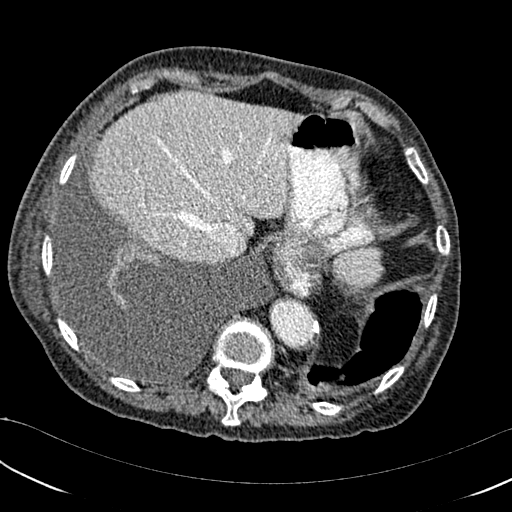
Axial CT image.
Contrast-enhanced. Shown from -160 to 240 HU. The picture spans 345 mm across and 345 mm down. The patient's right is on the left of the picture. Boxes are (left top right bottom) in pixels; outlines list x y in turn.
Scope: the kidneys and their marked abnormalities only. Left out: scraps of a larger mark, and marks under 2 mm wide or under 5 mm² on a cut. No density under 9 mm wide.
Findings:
This slice is less than 3 cm above the level of the kidney and shows no kidney.